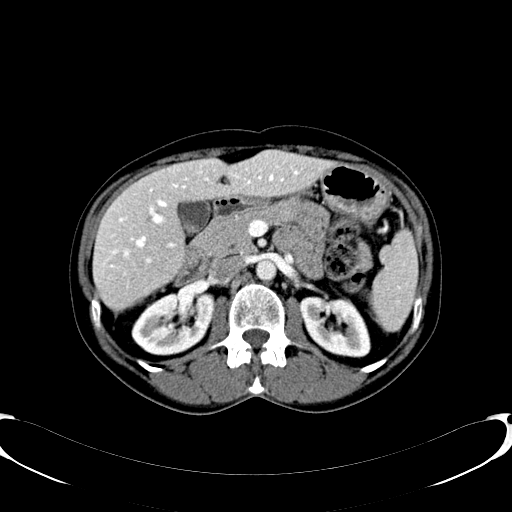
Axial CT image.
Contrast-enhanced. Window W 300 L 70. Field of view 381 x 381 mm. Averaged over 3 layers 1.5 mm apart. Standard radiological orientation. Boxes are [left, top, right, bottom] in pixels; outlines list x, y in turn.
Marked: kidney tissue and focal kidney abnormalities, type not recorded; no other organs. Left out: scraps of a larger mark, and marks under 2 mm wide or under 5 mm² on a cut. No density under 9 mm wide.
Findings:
Right kidney tissue: [130, 292, 216, 358], cut through its mid portion. The left renal parenchyma is at [299, 295, 372, 359].
No lesion is recorded in either kidney on this cut.